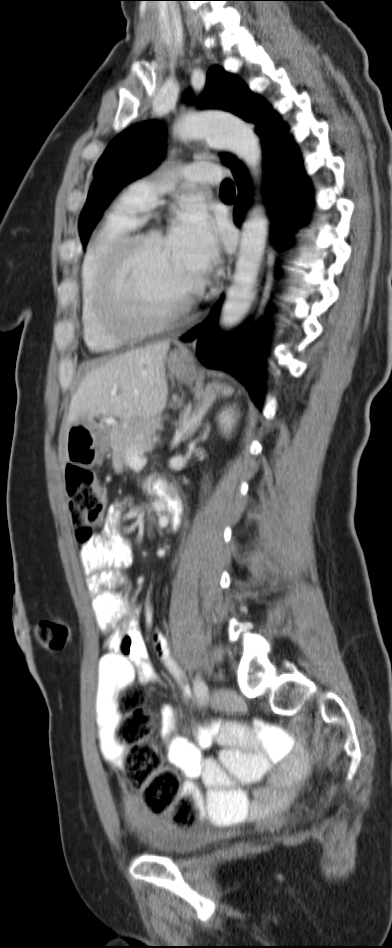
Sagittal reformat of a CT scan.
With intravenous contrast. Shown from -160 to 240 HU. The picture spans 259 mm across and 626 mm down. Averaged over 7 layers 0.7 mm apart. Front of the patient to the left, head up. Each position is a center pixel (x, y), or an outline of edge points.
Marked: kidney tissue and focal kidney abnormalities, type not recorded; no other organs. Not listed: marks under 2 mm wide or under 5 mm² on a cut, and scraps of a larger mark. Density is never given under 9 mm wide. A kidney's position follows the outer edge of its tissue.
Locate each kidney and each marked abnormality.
Left kidney tissue: outline (224, 409) (232, 409) (234, 410) (236, 414) (235, 429) (231, 434) (224, 434) (220, 429) (219, 419).
No focal abnormality is marked in the left kidney on this image.